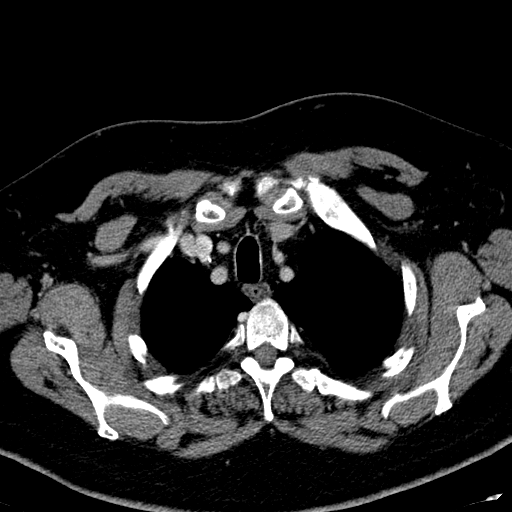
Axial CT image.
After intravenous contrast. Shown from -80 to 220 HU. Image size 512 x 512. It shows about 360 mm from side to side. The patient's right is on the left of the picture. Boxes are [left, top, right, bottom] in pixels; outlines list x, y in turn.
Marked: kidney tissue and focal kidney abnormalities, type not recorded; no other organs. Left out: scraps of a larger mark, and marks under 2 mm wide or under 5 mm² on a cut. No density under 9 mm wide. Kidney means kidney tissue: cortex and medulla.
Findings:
This slice is roughly 24 cm above the level of the kidneys and shows no kidney.